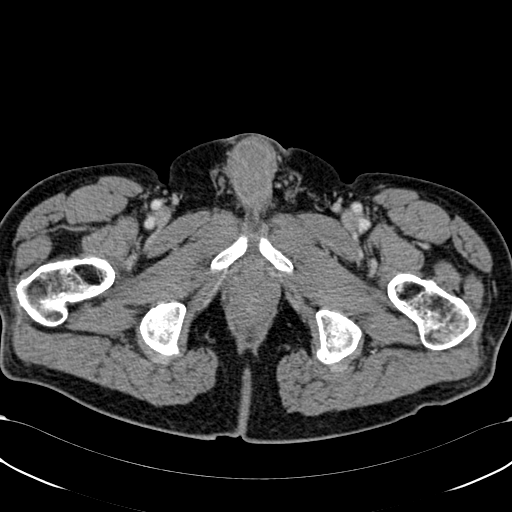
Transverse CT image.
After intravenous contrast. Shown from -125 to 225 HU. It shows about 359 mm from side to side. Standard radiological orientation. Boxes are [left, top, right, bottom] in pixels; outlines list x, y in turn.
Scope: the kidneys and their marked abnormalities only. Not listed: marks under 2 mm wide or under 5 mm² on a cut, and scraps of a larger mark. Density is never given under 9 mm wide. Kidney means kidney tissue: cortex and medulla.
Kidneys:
This slice is about 20 cm below the level of the kidneys and shows no kidney.